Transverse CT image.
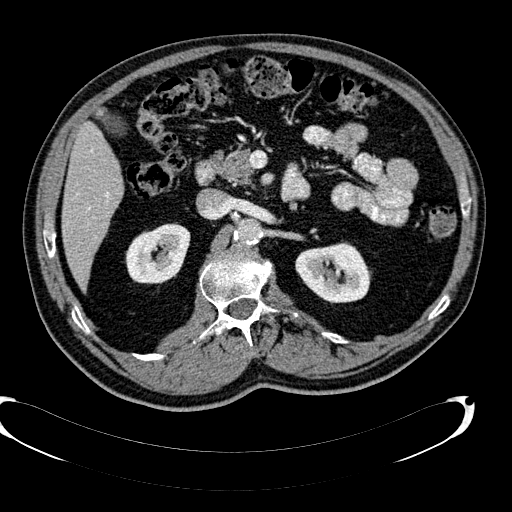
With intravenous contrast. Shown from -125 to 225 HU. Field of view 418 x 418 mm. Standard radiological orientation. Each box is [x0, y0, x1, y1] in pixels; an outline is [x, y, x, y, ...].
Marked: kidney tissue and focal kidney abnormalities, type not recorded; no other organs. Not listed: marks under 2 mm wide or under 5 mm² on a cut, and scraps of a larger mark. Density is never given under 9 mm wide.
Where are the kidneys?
Right kidney tissue: outline [167, 224, 180, 225, 181, 227, 186, 229, 190, 234, 190, 244, 187, 248, 183, 266, 180, 268, 179, 272, 175, 276, 168, 280, 165, 280, 164, 282, 137, 282, 131, 277, 129, 268, 127, 267, 127, 251, 129, 250, 131, 244, 134, 242, 137, 236, 143, 233, 152, 232, 153, 230], at the level of its upper pole. Left kidney tissue: outline [338, 244, 348, 244, 353, 246, 359, 252, 360, 255, 363, 257, 370, 277, 369, 289, 367, 290, 367, 293, 364, 298, 355, 301, 349, 301, 348, 303, 332, 303, 321, 298, 313, 290, 309, 288, 309, 286, 301, 278, 298, 271, 296, 271, 296, 260, 298, 259, 301, 252, 311, 249, 321, 249, 322, 247].
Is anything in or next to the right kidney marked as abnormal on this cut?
No. The right kidney shows no marked abnormality here.
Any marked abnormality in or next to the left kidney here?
No. The left kidney shows no marked abnormality here.